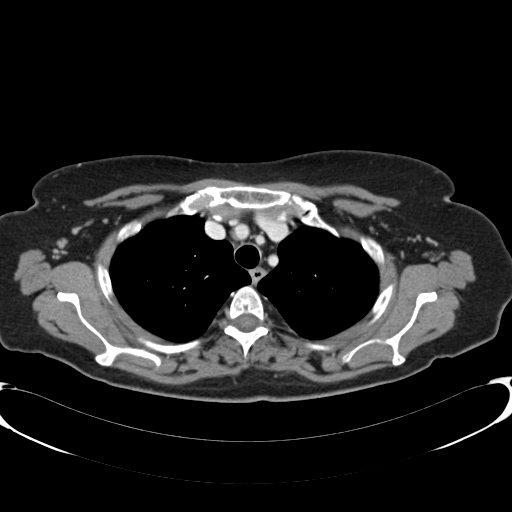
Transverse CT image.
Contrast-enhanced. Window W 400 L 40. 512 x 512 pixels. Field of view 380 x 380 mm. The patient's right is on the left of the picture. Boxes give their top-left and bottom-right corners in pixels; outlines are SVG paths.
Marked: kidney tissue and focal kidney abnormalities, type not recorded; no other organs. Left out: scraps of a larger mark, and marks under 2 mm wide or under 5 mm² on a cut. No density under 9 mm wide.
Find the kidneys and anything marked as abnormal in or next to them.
This slice is about 23 cm above the level of the kidney and shows no kidney.